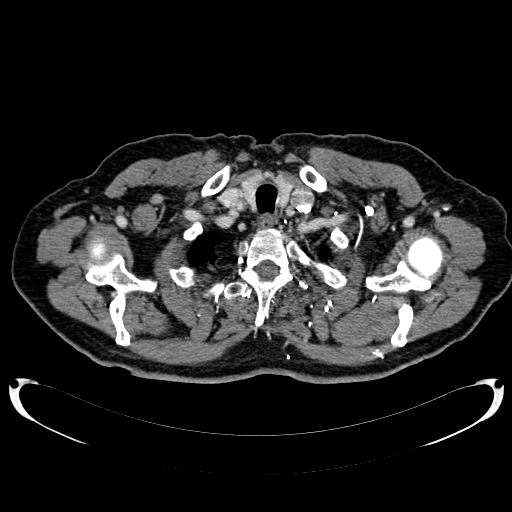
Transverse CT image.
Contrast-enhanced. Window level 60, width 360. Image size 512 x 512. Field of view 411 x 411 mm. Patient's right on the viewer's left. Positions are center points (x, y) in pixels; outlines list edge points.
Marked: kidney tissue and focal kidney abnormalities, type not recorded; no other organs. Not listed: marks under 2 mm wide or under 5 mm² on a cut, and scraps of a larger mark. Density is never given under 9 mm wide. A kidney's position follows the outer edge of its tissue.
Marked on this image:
No kidney is on this slice, which lies about 26 cm above the level of the kidneys.